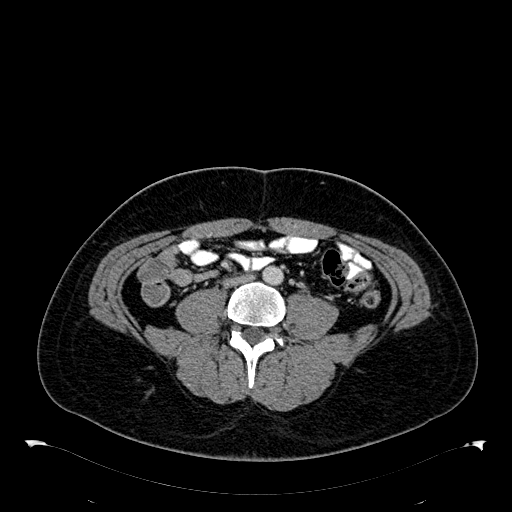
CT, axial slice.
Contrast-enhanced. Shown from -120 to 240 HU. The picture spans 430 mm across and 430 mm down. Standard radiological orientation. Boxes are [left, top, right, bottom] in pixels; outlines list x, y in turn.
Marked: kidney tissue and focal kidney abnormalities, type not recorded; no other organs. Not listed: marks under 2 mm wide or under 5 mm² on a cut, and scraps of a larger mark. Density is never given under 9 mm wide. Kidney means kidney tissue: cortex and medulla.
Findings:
This slice is roughly 4 cm below the level of the kidneys and shows no kidney.